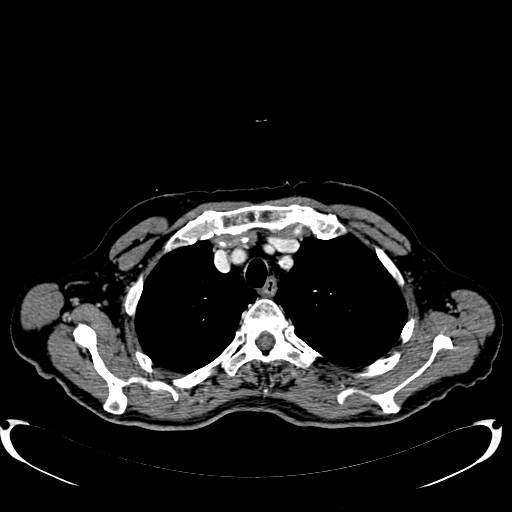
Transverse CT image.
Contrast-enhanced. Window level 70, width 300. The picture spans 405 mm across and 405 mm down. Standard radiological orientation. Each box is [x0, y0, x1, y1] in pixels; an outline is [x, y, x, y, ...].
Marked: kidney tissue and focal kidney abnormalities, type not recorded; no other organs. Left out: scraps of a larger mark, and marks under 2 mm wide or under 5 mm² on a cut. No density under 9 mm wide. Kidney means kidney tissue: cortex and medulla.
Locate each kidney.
This slice is about 24 cm above the level of the kidney and shows no kidney.
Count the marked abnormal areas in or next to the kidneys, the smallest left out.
None.